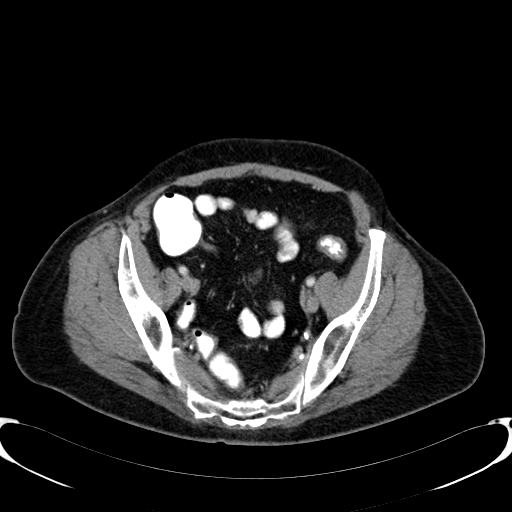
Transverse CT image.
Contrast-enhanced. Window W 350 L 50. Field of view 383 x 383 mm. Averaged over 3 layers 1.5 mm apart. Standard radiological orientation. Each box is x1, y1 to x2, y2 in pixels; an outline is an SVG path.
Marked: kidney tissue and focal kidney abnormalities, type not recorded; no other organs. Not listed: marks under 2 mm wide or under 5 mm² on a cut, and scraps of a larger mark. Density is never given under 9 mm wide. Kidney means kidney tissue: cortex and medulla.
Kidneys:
The slice lies below the level of the kidneys, by about 10 cm; no kidney tissue is cut.